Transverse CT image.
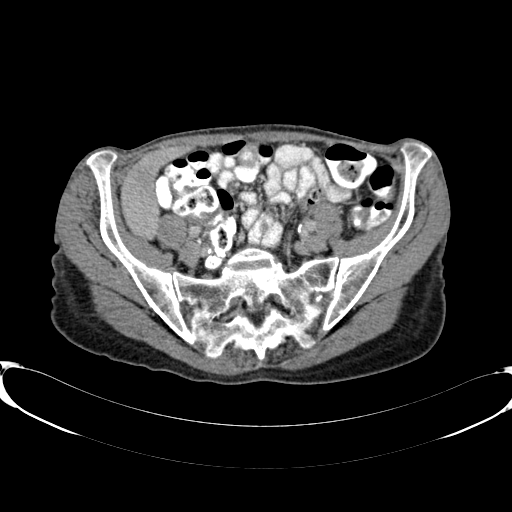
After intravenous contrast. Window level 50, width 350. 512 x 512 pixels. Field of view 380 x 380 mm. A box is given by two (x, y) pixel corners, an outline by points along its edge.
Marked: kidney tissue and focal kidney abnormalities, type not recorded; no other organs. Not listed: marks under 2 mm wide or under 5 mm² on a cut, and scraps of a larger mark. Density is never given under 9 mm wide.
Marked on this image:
No kidney is on this slice, which lies roughly 6 cm below the level of the kidneys.